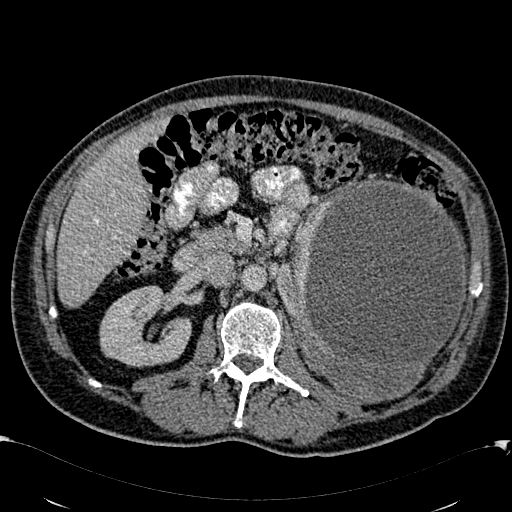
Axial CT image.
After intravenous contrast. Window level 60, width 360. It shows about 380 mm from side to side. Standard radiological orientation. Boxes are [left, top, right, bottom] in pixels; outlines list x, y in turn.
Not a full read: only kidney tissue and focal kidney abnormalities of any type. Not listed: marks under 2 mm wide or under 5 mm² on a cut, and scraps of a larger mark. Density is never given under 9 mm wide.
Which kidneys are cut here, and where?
Right kidney [99, 284, 193, 367], at the level of its mid portion. Left kidney tissue: outline [343, 186, 344, 188, 336, 193, 323, 207, 310, 238, 304, 278, 304, 303, 306, 315, 317, 330, 322, 341, 327, 346, 334, 352, 356, 363, 383, 367, 398, 363, 415, 361, 432, 355, 419, 377, 407, 391, 394, 399, 375, 404, 365, 404, 364, 402, 356, 401, 349, 398, 327, 380, 312, 370, 306, 362, 299, 348, 296, 336, 287, 314, 287, 309, 285, 308, 285, 303, 283, 303, 278, 289, 278, 271, 280, 270, 280, 266, 284, 264, 287, 259, 288, 262, 289, 260, 289, 251, 299, 235, 305, 221, 320, 200].
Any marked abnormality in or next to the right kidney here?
No. The right kidney shows no marked abnormality here.
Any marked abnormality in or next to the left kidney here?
Yes. 140 by 128 mm abnormality of the left kidney, outline [371, 180, 388, 180, 390, 182, 411, 186, 437, 203, 448, 214, 460, 235, 460, 241, 463, 244, 466, 266, 467, 286, 463, 307, 456, 322, 456, 325, 448, 340, 442, 343, 432, 355, 416, 361, 399, 363, 384, 367, 355, 363, 333, 352, 322, 342, 317, 331, 306, 316, 304, 304, 304, 277, 309, 242, 312, 231, 323, 206, 335, 193, 345, 186]; attenuation near 15 HU, lower than the kidney tissue beside it (about 55 HU).